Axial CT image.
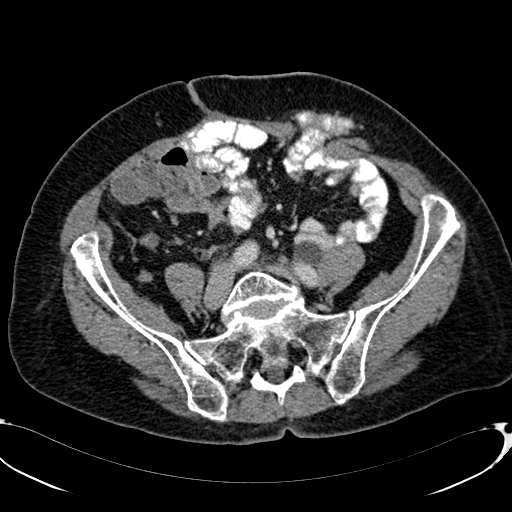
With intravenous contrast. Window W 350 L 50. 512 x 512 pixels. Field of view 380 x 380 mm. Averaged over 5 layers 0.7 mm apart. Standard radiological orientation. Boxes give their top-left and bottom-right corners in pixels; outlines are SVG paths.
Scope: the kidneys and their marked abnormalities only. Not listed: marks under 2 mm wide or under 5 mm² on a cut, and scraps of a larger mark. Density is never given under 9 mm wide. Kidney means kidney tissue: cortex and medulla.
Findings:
The slice lies below the level of the kidneys, by roughly 3 cm; no kidney tissue is cut.